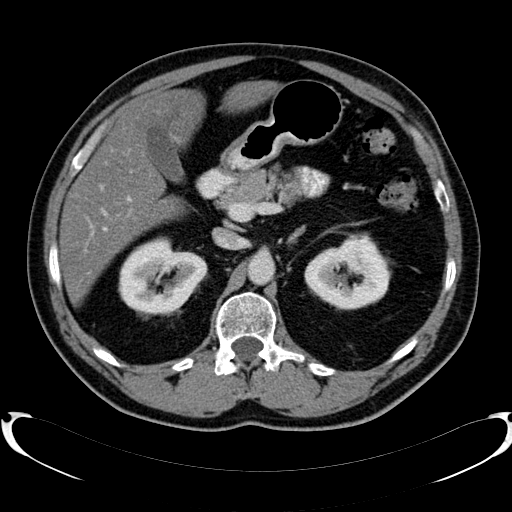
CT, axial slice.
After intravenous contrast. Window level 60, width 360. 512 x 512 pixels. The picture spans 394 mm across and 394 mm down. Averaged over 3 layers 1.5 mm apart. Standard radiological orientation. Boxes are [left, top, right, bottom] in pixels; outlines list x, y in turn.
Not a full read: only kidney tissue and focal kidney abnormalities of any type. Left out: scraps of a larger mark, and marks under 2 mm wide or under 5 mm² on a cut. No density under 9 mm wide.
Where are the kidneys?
Right kidney tissue: [117, 237, 210, 316]. Left kidney [303, 235, 390, 311]; the slice crosses its upper third.
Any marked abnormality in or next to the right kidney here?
None to list on this cut.
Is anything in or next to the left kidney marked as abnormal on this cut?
No. The left kidney shows no marked abnormality here.